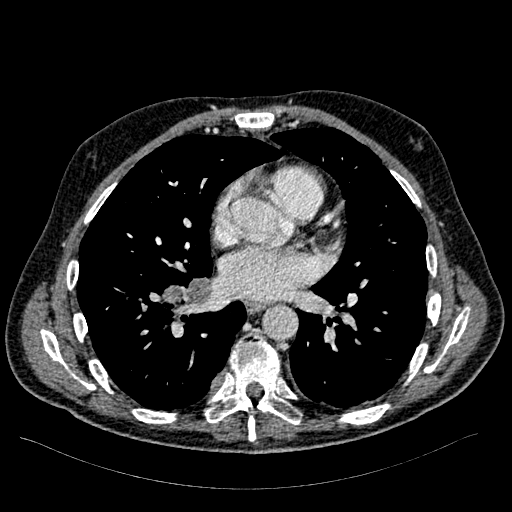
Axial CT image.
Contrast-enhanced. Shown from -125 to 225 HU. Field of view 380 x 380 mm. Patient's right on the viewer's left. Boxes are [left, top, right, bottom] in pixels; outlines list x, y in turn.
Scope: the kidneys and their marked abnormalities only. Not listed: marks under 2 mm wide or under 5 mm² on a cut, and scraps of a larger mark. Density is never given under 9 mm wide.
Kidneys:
No kidney is on this slice, which lies roughly 12 cm above the level of the kidneys.